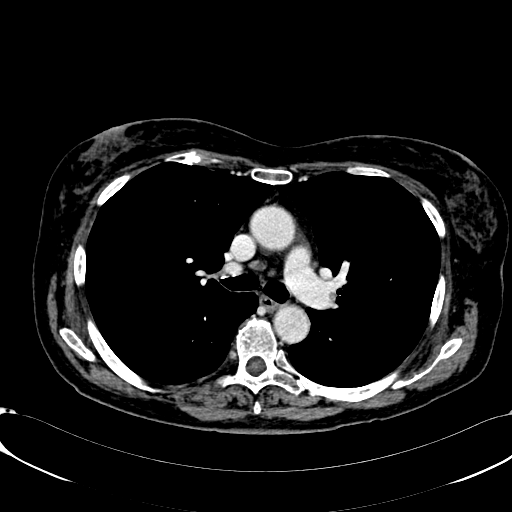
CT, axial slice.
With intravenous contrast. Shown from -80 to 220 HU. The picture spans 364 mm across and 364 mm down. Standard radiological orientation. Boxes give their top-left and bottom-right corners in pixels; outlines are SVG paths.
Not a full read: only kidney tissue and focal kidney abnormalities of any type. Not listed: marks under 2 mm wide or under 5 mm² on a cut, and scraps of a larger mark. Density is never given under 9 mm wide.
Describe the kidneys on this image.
The slice lies above the level of the kidneys, by about 18 cm; no kidney tissue is cut.